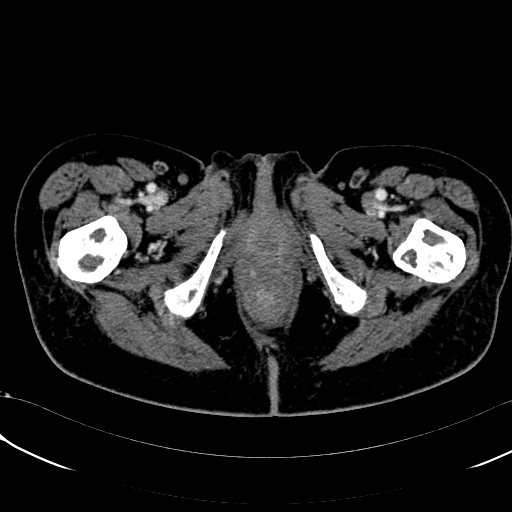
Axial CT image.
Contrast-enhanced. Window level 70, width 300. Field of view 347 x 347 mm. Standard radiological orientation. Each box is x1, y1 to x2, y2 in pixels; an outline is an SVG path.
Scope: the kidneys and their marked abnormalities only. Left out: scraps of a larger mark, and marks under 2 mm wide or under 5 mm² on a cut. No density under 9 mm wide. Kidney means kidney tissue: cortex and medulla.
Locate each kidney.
No kidney is on this slice, which lies roughly 19 cm below the level of the kidneys.
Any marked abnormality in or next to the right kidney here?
No.
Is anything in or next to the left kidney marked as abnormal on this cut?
No.